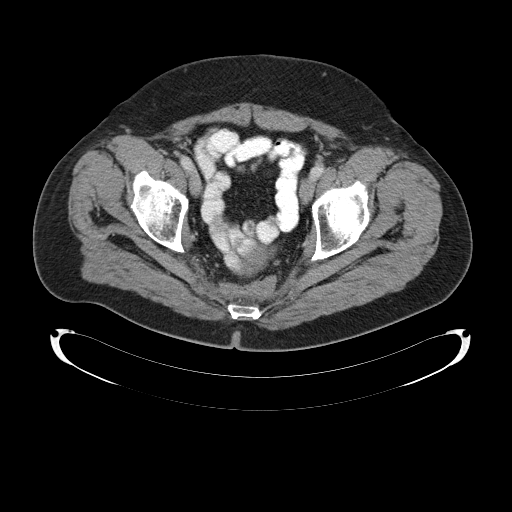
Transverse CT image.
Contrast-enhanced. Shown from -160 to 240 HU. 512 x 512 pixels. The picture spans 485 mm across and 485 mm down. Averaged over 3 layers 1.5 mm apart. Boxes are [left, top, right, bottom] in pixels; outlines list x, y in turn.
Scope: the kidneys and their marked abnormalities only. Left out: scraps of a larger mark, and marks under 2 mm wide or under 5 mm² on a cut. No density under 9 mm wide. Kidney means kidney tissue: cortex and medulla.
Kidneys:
This slice is roughly 13 cm below the level of the kidneys and shows no kidney.